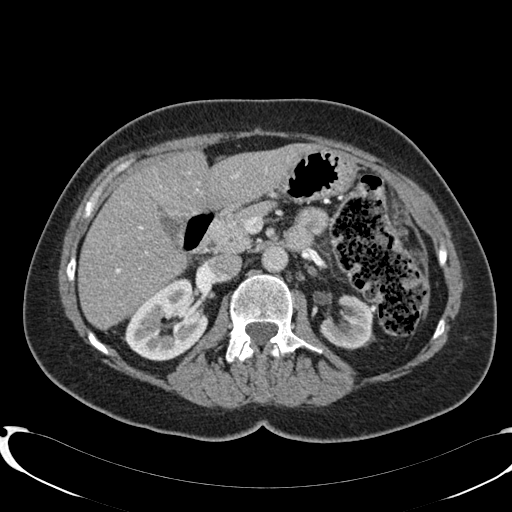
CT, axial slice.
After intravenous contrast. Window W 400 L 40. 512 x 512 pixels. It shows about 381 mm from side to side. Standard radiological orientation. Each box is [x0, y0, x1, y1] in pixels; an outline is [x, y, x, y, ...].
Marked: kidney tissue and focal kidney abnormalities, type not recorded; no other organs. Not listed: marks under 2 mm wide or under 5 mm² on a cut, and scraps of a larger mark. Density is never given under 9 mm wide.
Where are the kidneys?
Right kidney tissue: outline [180, 280, 187, 280, 191, 282, 191, 304, 189, 305, 189, 308, 179, 316, 171, 318, 162, 318, 160, 321, 160, 334, 172, 335, 173, 331, 175, 330, 176, 324, 179, 324, 181, 321, 196, 310, 200, 310, 207, 317, 206, 331, 192, 347, 190, 347, 187, 351, 181, 353, 179, 356, 160, 361, 148, 359, 147, 357, 141, 356, 139, 353, 133, 351, 130, 348, 128, 342, 126, 341, 126, 331, 128, 330, 130, 320, 132, 319, 133, 314, 153, 294, 159, 292, 161, 289, 166, 288, 173, 282]. Left kidney tissue: outline [344, 294, 359, 298, 365, 304, 370, 306, 370, 308, 374, 312, 374, 318, 372, 319, 372, 339, 370, 343, 365, 345, 364, 347, 354, 349, 346, 349, 340, 347, 339, 345, 333, 344, 331, 341, 329, 341, 321, 332, 321, 325, 328, 318, 332, 318, 338, 325, 343, 324, 345, 322, 343, 317, 341, 316, 341, 313, 344, 311, 344, 309, 339, 304, 339, 298], cut through its mid portion.
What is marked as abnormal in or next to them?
No focal abnormality is marked in either kidney on this image.